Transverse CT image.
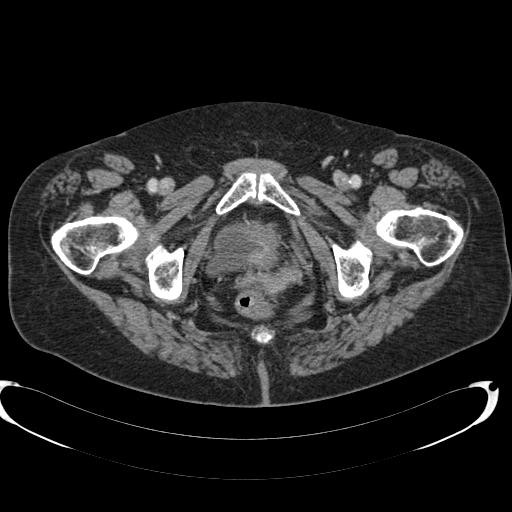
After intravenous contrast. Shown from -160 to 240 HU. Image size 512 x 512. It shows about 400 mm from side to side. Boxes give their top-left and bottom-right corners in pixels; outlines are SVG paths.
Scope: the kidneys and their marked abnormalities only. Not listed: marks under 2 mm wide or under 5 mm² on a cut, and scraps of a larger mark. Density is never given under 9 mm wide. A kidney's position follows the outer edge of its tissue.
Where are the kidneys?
This slice is about 16 cm below the level of the kidneys and shows no kidney.
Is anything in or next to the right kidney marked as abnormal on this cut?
No.
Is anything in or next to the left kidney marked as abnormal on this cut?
No.